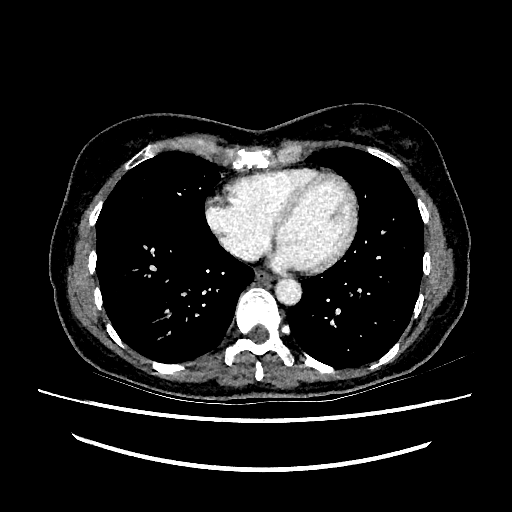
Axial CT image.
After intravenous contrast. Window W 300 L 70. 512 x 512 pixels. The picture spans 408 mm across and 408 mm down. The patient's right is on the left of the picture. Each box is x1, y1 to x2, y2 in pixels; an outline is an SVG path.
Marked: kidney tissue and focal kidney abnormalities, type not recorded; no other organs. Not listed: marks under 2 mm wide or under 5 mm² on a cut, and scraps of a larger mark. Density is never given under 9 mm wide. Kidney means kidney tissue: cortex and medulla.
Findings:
The slice lies above the level of the kidneys, by about 7 cm; no kidney tissue is cut.